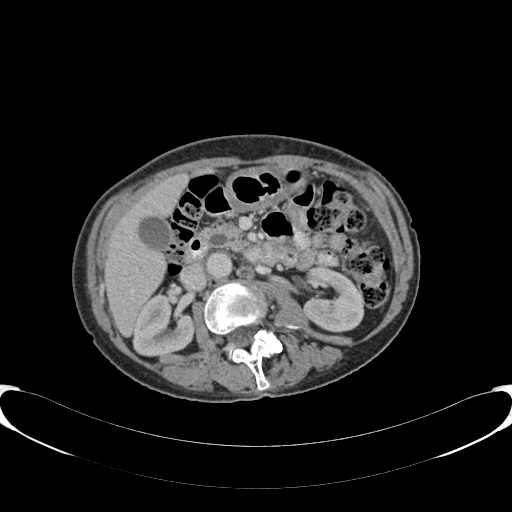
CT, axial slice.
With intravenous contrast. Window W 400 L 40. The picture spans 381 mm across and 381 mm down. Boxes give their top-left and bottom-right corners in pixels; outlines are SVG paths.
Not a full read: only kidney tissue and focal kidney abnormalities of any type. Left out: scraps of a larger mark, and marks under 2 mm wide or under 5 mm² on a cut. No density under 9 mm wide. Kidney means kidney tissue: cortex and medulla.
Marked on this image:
Right kidney tissue: x1=131 y1=294 x2=196 y2=358, cut through its mid portion. Left kidney tissue: x1=302 y1=266 x2=366 y2=334.
No focal abnormality is marked in either kidney on this image.